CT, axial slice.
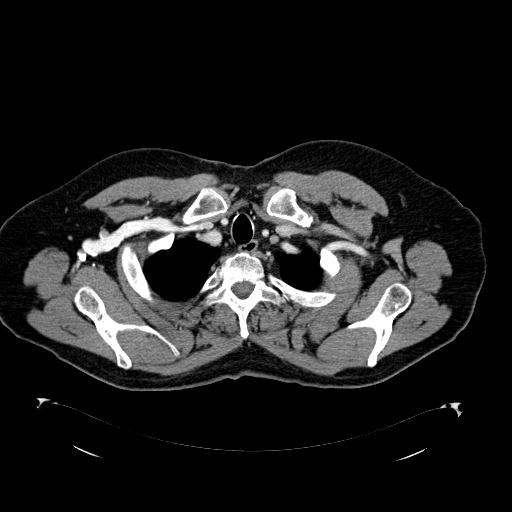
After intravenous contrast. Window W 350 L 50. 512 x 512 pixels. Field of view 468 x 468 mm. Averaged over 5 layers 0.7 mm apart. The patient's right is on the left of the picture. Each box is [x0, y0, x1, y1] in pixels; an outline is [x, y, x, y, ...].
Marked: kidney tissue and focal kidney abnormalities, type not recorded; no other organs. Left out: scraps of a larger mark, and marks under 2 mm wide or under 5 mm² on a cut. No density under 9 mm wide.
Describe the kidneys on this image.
The slice lies above the level of the kidneys, by roughly 25 cm; no kidney tissue is cut.